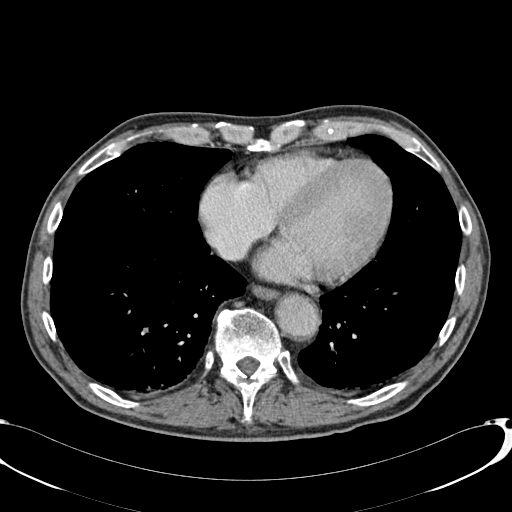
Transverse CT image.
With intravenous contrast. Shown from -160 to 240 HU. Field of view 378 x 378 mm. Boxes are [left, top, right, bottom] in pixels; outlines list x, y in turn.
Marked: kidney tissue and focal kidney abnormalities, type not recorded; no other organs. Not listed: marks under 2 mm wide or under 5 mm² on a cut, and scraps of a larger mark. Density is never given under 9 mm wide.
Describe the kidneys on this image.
The slice lies above the level of the kidneys, by about 9 cm; no kidney tissue is cut.